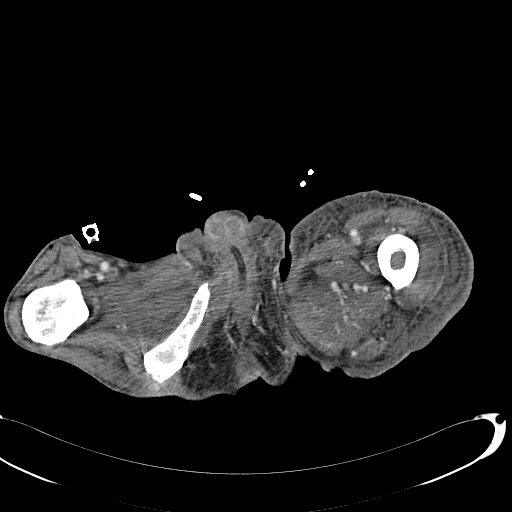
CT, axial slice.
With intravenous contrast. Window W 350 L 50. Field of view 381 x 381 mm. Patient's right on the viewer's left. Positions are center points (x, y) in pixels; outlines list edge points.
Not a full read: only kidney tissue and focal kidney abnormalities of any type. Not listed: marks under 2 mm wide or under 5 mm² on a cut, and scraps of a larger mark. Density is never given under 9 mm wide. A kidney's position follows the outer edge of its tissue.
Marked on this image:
No kidney is on this slice, which lies roughly 19 cm below the level of the kidney.